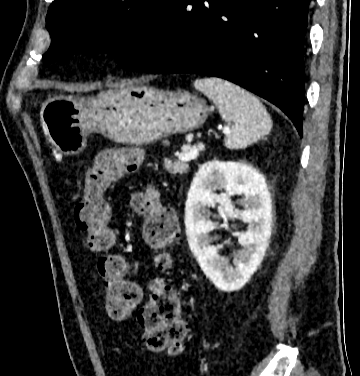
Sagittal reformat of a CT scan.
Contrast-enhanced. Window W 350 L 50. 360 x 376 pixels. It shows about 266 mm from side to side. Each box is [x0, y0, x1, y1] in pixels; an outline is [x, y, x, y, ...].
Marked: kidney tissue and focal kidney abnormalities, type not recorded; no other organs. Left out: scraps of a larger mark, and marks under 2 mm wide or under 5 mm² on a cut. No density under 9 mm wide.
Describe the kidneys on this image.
Left kidney tissue: outline [214, 160, 245, 163, 254, 168, 264, 176, 265, 181, 268, 185, 270, 196, 272, 198, 273, 228, 272, 233, 270, 235, 269, 246, 266, 251, 265, 257, 258, 267, 258, 269, 250, 278, 250, 280, 240, 290, 234, 292, 222, 292, 212, 284, 212, 282, 204, 274, 199, 264, 193, 257, 191, 250, 189, 248, 188, 238, 186, 234, 185, 205, 187, 203, 189, 189, 200, 167, 205, 162].
No lesion is recorded in the left kidney on this cut.